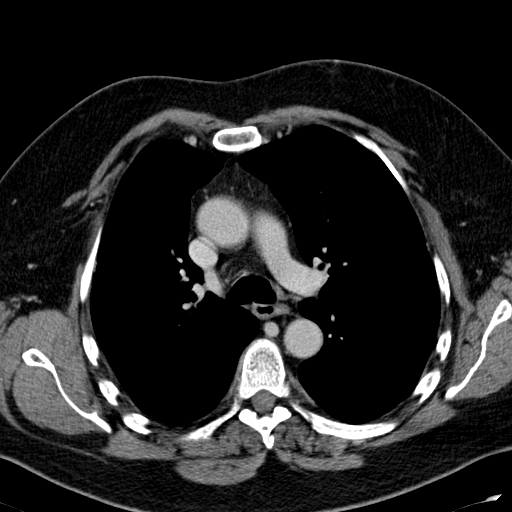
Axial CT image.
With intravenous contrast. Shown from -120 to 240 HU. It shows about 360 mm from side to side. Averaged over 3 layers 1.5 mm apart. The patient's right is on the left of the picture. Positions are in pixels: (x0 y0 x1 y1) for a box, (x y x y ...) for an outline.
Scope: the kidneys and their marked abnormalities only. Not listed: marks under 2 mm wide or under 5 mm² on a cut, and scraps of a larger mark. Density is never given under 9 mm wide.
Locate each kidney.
No kidney is on this slice, which lies about 17 cm above the level of the kidneys.
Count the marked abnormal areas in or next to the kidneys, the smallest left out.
None.